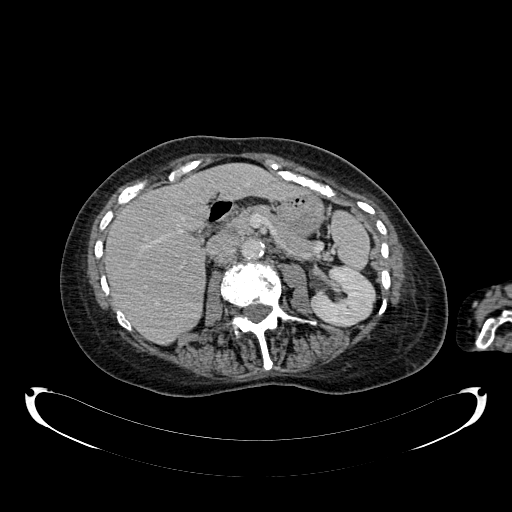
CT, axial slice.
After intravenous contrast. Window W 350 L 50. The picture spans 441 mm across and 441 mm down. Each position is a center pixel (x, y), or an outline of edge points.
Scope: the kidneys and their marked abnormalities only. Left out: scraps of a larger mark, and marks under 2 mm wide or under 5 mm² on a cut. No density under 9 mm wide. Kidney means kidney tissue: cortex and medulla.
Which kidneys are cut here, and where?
The right kidney is not seen on this cut. Left kidney tissue: outline (336, 267) (353, 268) (363, 275) (372, 284) (376, 292) (376, 302) (374, 302) (374, 306) (370, 316) (347, 328) (341, 326) (334, 326) (322, 320) (316, 315) (311, 305) (311, 298) (317, 292) (324, 292) (328, 294) (331, 300) (337, 303) (339, 303) (347, 297) (347, 295) (344, 293) (344, 288) (339, 283) (332, 280) (328, 275) (330, 269), cut through its middle third.
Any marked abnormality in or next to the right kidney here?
No.
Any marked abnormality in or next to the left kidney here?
No. No lesion is recorded in the left kidney on this cut.